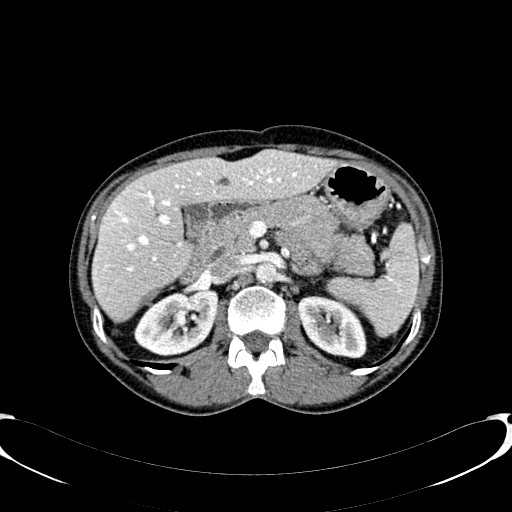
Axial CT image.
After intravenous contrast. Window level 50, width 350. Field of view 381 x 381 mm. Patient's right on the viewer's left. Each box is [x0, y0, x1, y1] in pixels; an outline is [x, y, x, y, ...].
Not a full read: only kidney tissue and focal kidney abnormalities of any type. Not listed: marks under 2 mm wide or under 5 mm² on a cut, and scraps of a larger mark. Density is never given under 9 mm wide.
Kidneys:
Right kidney [134, 288, 220, 358], at the level of its middle third. Left kidney [296, 295, 368, 360], cut through its upper third.
No focal abnormality is marked in either kidney on this image.